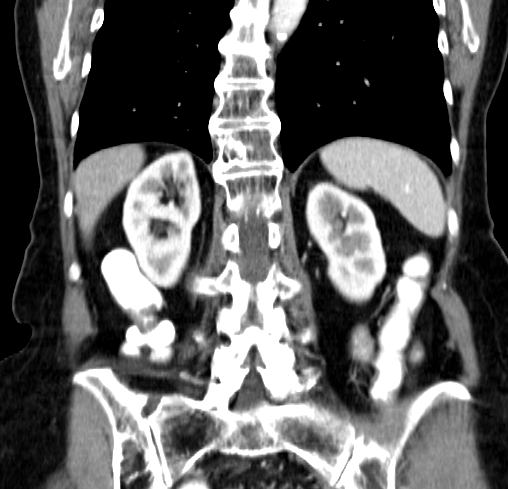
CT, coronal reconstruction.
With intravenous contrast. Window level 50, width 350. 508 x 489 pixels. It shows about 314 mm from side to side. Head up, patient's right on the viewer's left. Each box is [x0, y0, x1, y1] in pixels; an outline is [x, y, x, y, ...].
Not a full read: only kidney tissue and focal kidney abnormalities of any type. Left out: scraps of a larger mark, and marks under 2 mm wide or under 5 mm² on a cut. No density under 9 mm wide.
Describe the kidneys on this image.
Right kidney tissue: [120, 146, 203, 289]. Left kidney [304, 181, 388, 303].
No focal abnormality is marked in either kidney on this image.